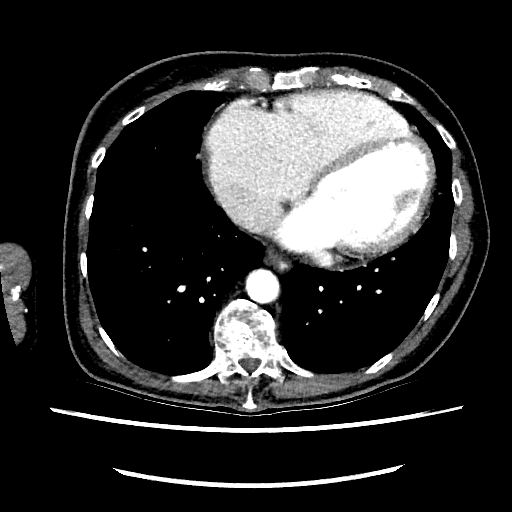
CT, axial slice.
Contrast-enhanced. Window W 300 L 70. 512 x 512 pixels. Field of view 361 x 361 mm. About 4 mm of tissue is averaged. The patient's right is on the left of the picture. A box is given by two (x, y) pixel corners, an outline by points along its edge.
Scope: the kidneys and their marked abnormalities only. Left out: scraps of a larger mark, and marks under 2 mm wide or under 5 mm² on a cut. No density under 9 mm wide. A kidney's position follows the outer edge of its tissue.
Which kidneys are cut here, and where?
The slice lies above the level of the kidneys, by roughly 3 cm; no kidney tissue is cut.
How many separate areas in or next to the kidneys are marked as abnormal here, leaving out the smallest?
None.